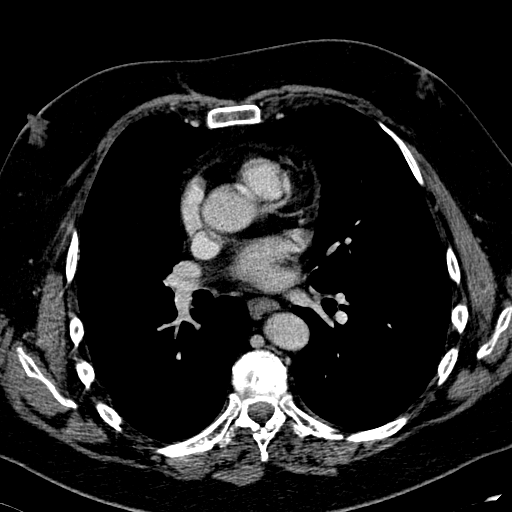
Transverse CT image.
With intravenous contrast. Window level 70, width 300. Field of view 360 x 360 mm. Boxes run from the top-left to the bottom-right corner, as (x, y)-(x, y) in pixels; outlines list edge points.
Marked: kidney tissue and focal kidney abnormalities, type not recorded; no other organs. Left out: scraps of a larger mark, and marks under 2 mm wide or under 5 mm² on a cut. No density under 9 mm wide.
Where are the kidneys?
This slice is about 13 cm above the level of the kidneys and shows no kidney.
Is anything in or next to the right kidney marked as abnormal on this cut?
No.
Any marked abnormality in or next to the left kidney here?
No.